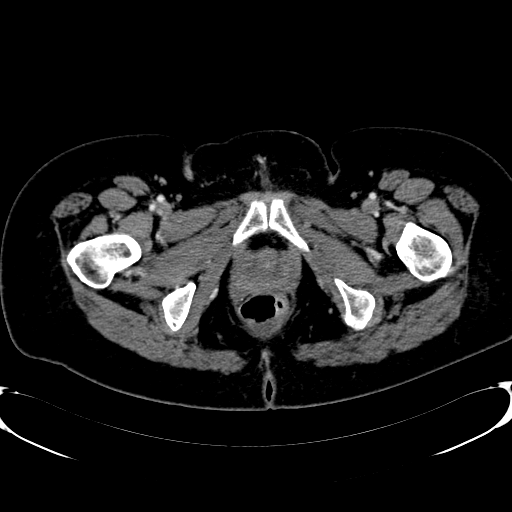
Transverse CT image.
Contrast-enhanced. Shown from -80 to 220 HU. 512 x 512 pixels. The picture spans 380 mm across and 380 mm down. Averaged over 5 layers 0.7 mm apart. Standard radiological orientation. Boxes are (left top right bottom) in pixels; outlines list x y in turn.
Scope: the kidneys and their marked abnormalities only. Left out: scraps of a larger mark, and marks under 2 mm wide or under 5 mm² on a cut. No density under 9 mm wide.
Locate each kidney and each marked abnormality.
This slice is roughly 19 cm below the level of the kidney and shows no kidney.